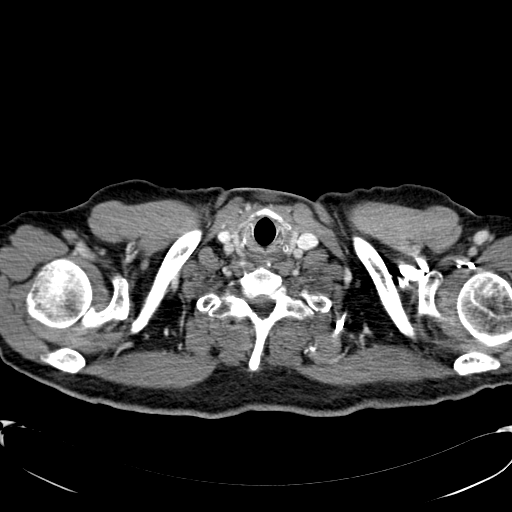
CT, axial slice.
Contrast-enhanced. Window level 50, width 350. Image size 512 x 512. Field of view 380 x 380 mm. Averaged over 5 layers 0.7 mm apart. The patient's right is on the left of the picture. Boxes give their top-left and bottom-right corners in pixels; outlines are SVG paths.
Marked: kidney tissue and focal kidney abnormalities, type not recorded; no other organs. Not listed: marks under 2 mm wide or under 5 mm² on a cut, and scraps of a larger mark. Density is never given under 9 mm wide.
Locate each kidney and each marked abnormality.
No kidney is on this slice, which lies about 28 cm above the level of the kidney.